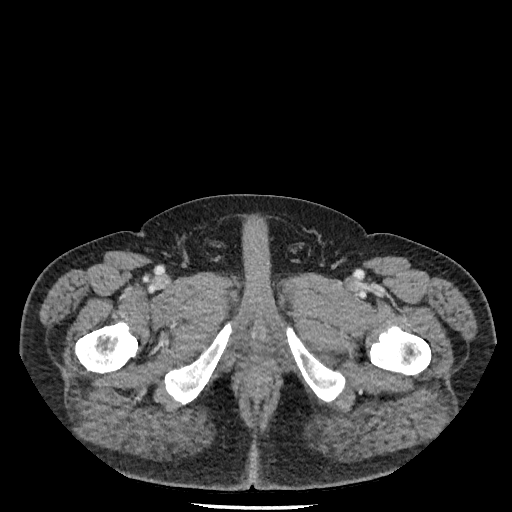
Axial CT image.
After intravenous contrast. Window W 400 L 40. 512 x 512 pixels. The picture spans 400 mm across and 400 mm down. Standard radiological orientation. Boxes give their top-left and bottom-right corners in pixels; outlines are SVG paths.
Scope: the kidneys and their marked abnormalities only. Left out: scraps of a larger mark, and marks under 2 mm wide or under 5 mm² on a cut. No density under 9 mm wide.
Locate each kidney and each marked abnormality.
The slice lies below the level of the kidney, by about 21 cm; no kidney tissue is cut.